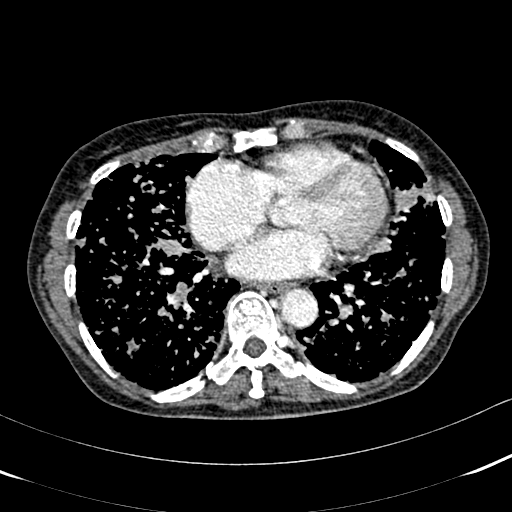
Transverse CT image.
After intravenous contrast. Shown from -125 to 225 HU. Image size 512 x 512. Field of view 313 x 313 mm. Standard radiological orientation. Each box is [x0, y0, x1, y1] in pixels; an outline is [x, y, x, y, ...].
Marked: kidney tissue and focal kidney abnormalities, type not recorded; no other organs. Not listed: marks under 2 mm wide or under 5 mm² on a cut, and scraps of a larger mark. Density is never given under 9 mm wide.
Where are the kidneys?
No kidney is on this slice, which lies about 7 cm above the level of the kidneys.
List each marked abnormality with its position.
None.